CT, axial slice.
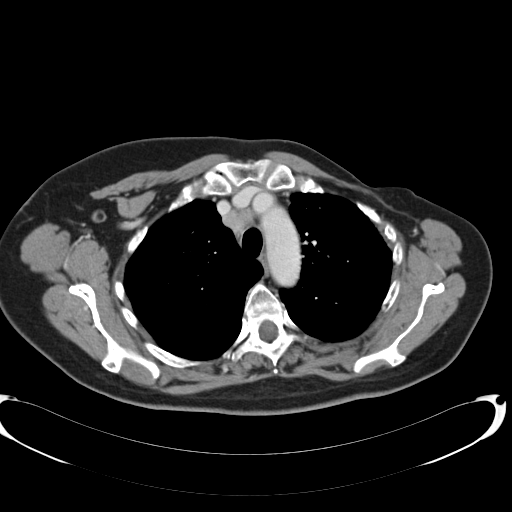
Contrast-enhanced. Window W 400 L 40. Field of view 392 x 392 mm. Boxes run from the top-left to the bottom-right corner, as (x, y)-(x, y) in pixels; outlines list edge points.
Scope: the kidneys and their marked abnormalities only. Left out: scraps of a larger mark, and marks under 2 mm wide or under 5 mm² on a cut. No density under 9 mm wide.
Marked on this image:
No kidney is on this slice, which lies roughly 20 cm above the level of the kidneys.